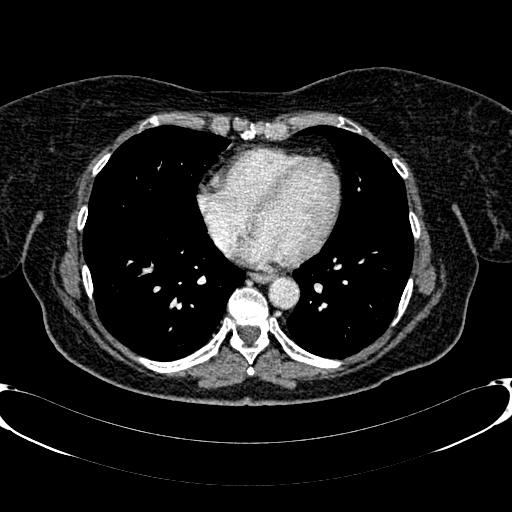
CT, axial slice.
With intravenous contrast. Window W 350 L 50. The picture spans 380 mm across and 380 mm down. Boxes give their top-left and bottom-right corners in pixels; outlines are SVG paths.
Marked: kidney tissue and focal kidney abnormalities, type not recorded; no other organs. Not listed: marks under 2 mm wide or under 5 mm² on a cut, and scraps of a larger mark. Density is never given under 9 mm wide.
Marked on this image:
This slice is about 10 cm above the level of the kidney and shows no kidney.